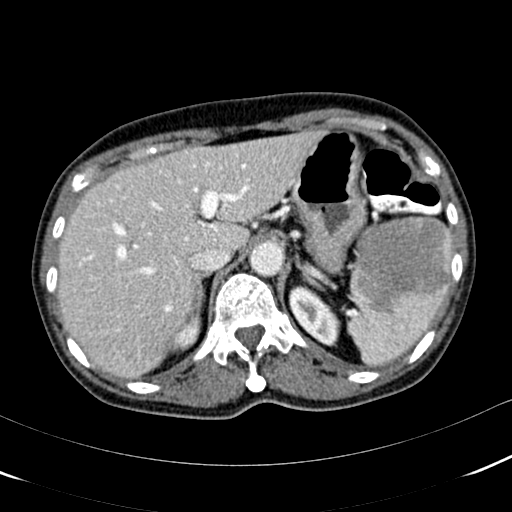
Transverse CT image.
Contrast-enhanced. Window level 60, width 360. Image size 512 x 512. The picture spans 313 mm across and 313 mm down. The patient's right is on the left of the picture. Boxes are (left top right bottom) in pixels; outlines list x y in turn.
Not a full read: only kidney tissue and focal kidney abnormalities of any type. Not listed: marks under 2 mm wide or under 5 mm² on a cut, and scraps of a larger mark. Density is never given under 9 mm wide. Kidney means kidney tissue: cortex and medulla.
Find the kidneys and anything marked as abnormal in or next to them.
Right kidney (176 320 200 349), at the level of its upper pole. The left renal parenchyma is at (289 286 341 347), at the level of its upper pole.
The right kidney shows no marked focal abnormality here.